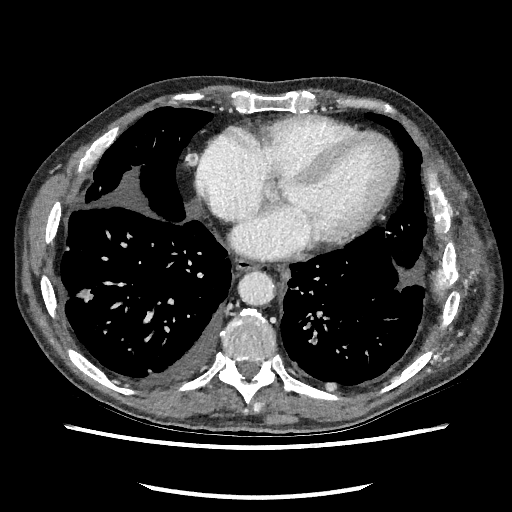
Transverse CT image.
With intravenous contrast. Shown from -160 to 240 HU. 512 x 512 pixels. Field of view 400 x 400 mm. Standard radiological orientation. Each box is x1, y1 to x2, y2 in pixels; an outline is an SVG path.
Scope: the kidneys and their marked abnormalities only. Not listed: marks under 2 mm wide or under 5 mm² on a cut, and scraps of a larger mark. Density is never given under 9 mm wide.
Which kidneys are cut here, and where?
No kidney is on this slice, which lies about 6 cm above the level of the kidneys.
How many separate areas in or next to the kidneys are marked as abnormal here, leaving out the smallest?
None.